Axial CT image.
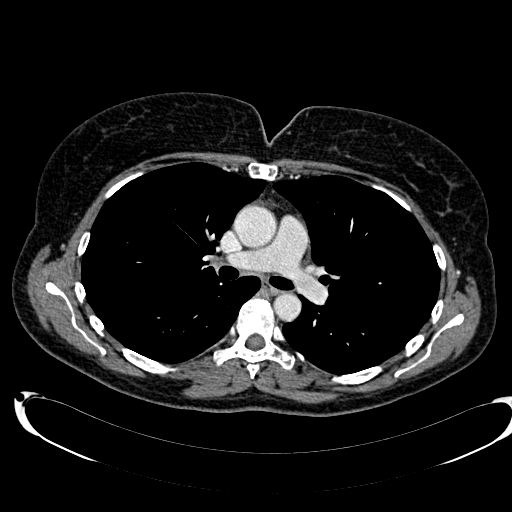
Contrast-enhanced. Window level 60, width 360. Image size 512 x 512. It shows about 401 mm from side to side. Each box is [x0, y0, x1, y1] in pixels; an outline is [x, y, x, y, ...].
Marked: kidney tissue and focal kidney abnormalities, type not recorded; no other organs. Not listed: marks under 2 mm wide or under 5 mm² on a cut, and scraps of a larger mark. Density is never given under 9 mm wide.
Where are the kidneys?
The slice lies above the level of the kidneys, by roughly 16 cm; no kidney tissue is cut.
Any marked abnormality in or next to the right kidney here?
No.
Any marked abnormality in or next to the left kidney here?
No.